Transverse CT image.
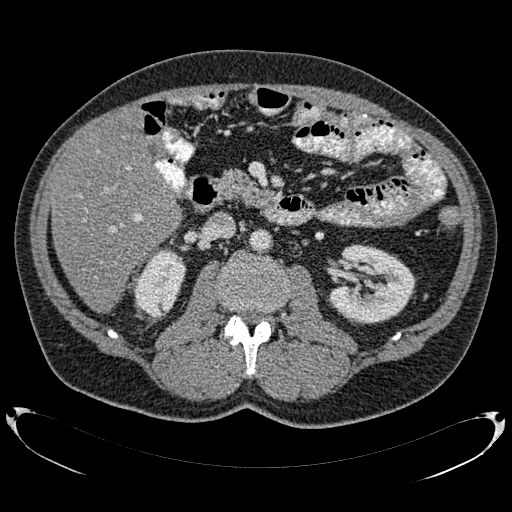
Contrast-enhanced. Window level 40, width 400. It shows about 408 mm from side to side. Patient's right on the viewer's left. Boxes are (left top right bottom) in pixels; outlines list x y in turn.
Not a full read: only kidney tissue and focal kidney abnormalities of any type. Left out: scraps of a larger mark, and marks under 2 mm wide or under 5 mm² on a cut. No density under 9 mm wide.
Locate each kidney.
Right kidney tissue: (134 250 186 319); the slice crosses its upper pole. Left kidney (327 243 416 325); the slice crosses its mid portion.
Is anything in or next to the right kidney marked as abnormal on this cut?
No. The right kidney shows no marked focal abnormality here.
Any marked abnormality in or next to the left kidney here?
No. The left kidney shows no marked focal abnormality here.